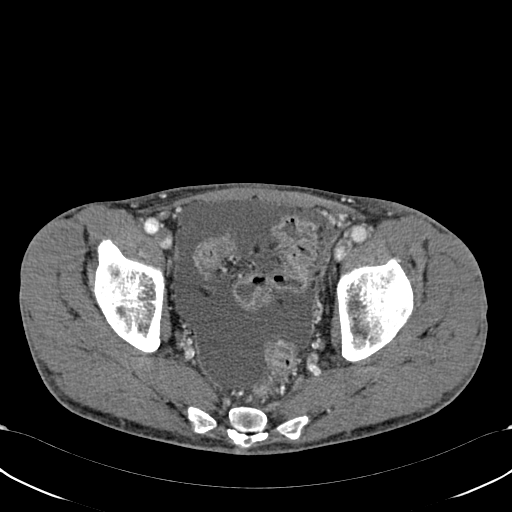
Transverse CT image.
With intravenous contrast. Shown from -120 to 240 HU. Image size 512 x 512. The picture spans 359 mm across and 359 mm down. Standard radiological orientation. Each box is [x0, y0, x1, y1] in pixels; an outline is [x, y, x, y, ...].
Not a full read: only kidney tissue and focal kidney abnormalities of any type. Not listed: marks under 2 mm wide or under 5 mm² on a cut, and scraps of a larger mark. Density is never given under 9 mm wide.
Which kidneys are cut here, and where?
This slice is about 12 cm below the level of the kidney and shows no kidney.
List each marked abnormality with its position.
None.